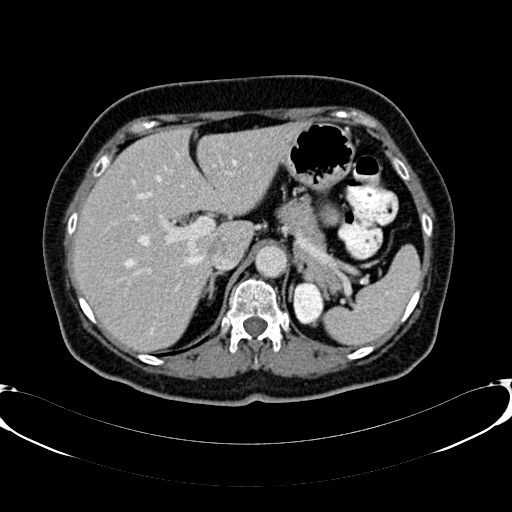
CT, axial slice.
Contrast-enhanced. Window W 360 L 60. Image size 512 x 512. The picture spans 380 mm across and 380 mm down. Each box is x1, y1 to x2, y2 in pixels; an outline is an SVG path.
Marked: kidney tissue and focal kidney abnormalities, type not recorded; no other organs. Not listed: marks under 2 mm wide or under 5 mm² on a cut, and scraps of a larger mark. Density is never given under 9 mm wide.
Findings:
No kidney is on this slice, which lies less than 3 cm above the level of the kidney.